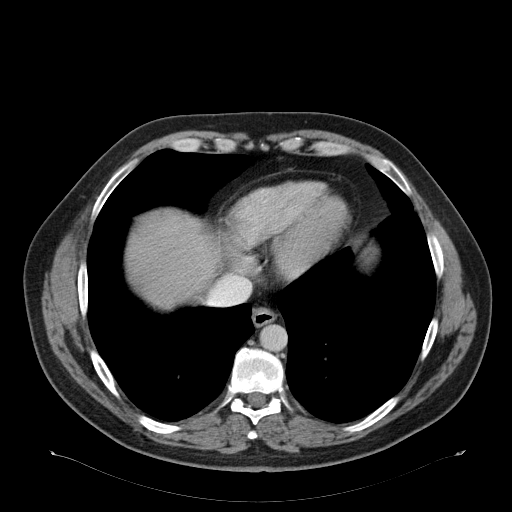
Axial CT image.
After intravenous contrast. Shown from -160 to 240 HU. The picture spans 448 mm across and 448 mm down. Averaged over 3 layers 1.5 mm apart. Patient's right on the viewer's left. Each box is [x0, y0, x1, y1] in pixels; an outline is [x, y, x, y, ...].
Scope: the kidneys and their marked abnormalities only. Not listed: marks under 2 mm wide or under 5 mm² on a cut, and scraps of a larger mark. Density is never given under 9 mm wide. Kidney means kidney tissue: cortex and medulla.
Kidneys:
The slice lies above the level of the kidneys, by roughly 8 cm; no kidney tissue is cut.